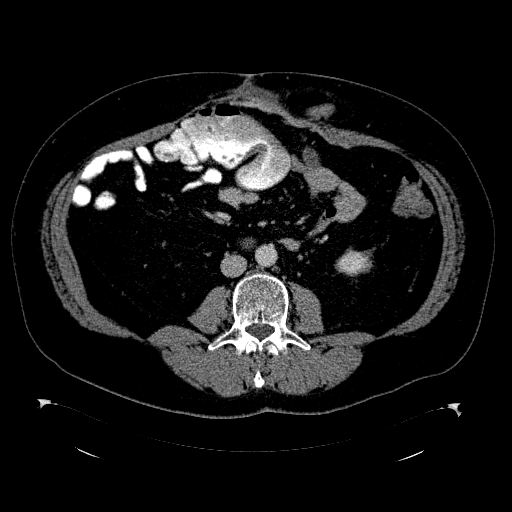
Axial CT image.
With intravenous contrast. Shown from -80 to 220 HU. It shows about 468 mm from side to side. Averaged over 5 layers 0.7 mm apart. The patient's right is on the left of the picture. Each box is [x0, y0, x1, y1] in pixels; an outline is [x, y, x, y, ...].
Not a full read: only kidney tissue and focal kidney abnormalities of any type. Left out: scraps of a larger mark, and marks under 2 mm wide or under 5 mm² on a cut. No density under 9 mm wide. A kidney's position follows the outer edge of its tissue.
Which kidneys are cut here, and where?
The right kidney is not seen on this cut. Left kidney [334, 249, 374, 278], cut through its lower pole.
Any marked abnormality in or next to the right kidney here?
No.
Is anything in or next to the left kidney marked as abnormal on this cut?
No. The left kidney shows no marked abnormality here.